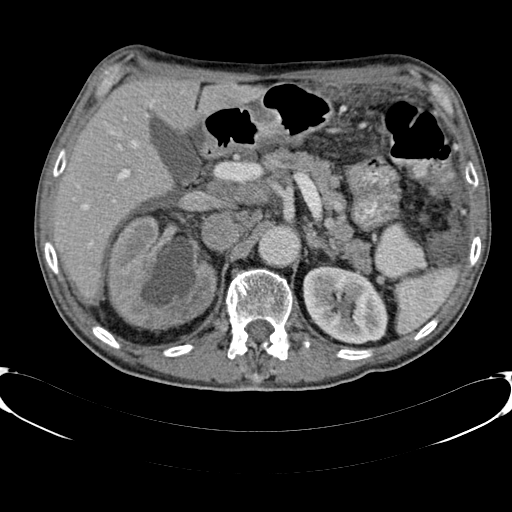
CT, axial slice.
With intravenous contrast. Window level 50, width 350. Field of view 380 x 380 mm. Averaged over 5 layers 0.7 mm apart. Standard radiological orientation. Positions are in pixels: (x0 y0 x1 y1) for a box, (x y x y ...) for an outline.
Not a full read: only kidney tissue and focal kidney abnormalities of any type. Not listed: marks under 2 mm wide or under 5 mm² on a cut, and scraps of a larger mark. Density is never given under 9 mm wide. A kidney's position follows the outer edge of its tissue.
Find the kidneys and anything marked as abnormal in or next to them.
Right kidney (106 215 219 332). Left kidney tissue: (302 264 388 345).
Right renal lesion, at (189 293 201 306); only its edge is cut here.